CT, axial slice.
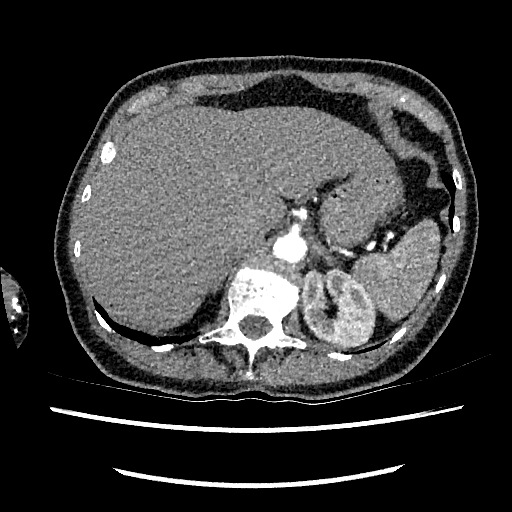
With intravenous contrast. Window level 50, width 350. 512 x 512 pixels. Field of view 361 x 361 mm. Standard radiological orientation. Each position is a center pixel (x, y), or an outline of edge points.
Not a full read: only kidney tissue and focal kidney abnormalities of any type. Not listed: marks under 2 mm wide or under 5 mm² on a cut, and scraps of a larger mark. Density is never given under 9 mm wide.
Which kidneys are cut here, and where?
No right kidney on this image. Left kidney tissue: outline (332, 270) (342, 270) (343, 272) (358, 281) (373, 301) (375, 308) (374, 328) (369, 338) (359, 346) (346, 346) (342, 344) (336, 344) (319, 338) (309, 327) (304, 317) (305, 303) (303, 301) (303, 288) (306, 276) (310, 272) (318, 272) (325, 276).
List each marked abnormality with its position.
No focal abnormality is marked in the left kidney on this image.